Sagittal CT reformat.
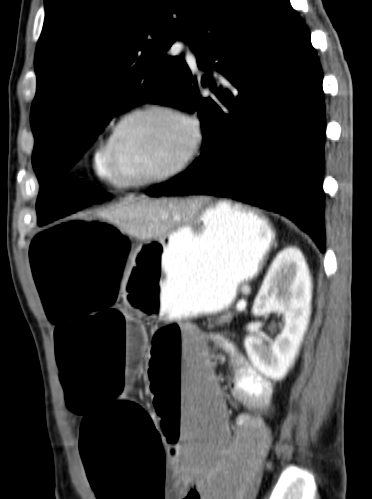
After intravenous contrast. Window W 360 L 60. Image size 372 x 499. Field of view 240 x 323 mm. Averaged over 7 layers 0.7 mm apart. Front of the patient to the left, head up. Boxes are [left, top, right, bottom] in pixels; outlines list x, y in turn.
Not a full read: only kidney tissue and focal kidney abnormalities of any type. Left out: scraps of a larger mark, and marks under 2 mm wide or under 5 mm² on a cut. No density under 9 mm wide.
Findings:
Left kidney tissue: [242, 245, 314, 381].
The left kidney shows no marked focal abnormality here.